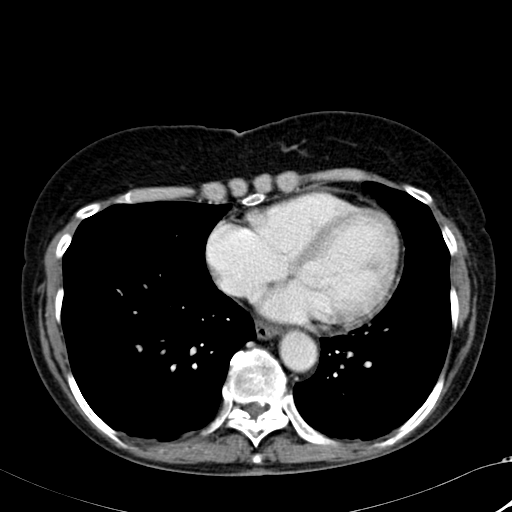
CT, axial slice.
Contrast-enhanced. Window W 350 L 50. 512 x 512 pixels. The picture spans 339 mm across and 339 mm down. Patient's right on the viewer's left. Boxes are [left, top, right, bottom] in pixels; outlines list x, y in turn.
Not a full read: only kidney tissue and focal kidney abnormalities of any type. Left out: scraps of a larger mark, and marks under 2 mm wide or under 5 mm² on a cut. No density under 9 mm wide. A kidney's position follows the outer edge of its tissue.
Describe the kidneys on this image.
No kidney is on this slice, which lies about 8 cm above the level of the kidney.